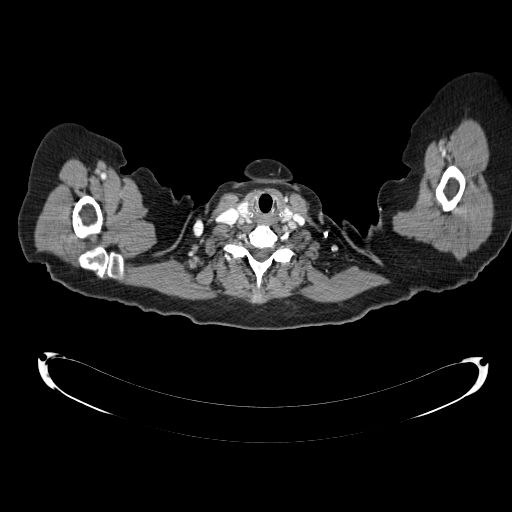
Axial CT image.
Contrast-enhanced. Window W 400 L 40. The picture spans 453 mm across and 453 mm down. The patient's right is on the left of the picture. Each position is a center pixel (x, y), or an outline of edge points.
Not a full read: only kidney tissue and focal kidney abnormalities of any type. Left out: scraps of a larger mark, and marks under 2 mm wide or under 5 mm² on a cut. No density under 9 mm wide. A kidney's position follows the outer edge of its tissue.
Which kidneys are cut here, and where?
The slice lies above the level of the kidneys, by about 29 cm; no kidney tissue is cut.
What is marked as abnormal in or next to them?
None.